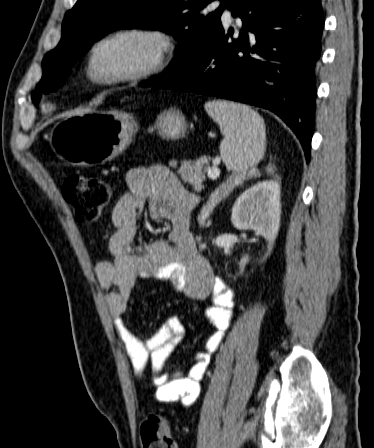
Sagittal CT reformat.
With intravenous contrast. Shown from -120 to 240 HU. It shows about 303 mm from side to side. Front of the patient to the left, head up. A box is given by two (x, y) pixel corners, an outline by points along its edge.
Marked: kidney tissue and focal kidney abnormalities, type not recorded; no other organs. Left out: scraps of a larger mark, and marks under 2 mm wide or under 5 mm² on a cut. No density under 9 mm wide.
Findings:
Left kidney tissue: outline (267, 180) (276, 180) (280, 182) (281, 205) (280, 225) (278, 227) (273, 250) (271, 252) (267, 251) (268, 242) (266, 239) (255, 235) (247, 229) (236, 229) (231, 222) (231, 213) (233, 211) (233, 207) (236, 200) (253, 185) (256, 185) (261, 181).
Lesion in the left renal pelvis, at (238, 258)-(251, 266); only its edge is cut here.